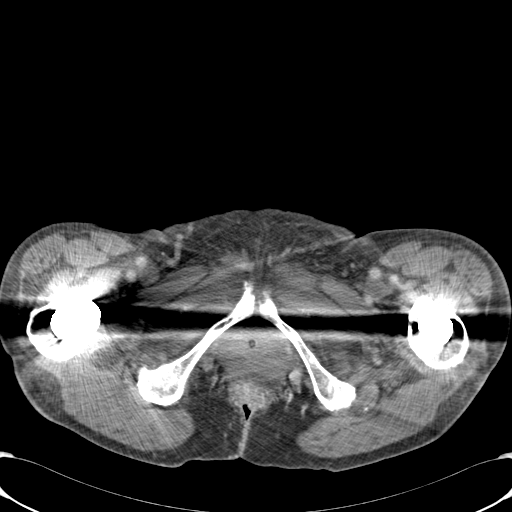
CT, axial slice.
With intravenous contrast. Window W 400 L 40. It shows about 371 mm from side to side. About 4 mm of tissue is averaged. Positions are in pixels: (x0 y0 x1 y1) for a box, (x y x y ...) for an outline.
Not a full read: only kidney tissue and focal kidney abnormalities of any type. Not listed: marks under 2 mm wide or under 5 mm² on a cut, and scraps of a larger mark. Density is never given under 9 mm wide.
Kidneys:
The slice lies below the level of the kidneys, by roughly 20 cm; no kidney tissue is cut.